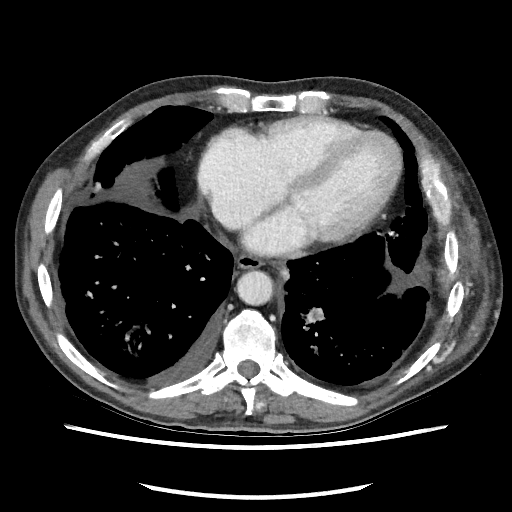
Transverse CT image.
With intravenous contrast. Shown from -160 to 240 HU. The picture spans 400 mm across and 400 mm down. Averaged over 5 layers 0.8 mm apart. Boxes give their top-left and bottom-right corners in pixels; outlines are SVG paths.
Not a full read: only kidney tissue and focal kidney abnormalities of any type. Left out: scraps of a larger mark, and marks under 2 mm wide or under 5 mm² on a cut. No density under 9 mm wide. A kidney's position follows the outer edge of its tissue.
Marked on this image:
The slice lies above the level of the kidneys, by roughly 6 cm; no kidney tissue is cut.